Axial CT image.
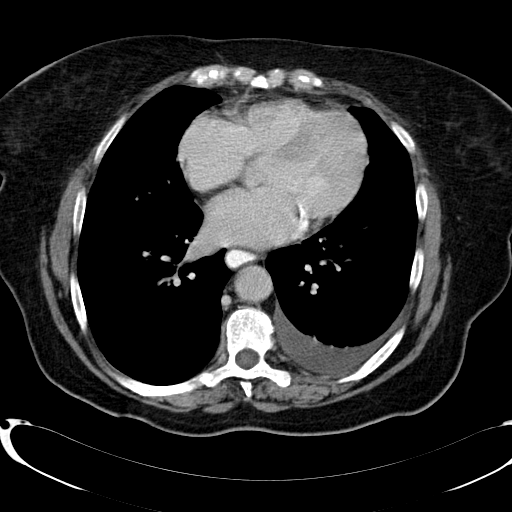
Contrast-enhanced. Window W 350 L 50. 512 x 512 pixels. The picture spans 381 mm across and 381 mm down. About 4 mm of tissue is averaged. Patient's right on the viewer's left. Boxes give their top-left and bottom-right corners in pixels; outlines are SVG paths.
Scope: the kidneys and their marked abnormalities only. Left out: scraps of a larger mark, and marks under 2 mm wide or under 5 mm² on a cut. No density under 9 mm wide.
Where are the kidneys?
No kidney is on this slice, which lies about 8 cm above the level of the kidneys.
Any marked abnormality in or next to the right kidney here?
No.
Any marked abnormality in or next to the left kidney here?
No.